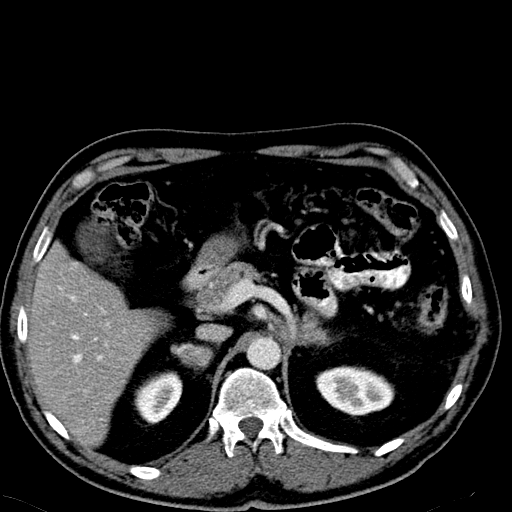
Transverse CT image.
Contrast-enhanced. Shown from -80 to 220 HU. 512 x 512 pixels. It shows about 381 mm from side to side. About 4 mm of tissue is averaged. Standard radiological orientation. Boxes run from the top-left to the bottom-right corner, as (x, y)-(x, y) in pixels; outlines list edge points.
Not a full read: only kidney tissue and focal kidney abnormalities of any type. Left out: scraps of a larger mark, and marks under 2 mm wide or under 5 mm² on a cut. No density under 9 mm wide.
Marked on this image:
Right kidney (134, 372)-(183, 424), at the level of its upper pole. Left kidney tissue: (315, 365)-(394, 417); the slice crosses its upper pole.
No lesion is recorded in either kidney on this cut.